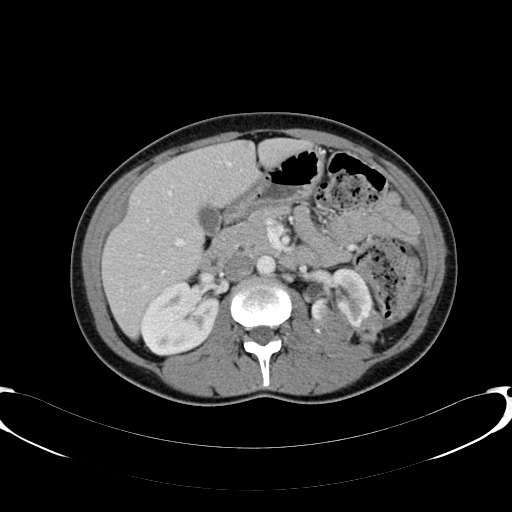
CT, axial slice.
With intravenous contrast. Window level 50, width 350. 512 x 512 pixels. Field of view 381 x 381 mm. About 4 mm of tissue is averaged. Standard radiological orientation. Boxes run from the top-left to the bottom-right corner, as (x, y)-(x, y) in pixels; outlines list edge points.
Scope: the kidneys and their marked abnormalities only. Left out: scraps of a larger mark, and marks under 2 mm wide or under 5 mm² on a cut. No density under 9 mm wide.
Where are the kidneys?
Right kidney tissue: outline (181, 283) (188, 284) (189, 288) (193, 289) (196, 295) (200, 298) (216, 299) (218, 302) (218, 311) (215, 316) (210, 333) (206, 339) (201, 343) (191, 349) (186, 350) (185, 352) (170, 355) (158, 355) (158, 353) (152, 352) (153, 350) (145, 341) (143, 337) (142, 322) (149, 305) (165, 290), cut through its interpolar region. Left kidney tissue: outline (341, 269) (350, 269) (358, 274) (366, 284) (369, 291) (369, 295) (371, 296) (371, 307) (368, 313) (357, 326) (350, 324) (338, 312) (329, 314) (319, 320) (312, 319) (312, 310) (314, 304) (319, 299) (325, 298) (328, 307) (333, 311) (338, 307) (341, 298) (348, 291) (348, 290) (344, 286) (339, 286) (334, 282) (335, 273).
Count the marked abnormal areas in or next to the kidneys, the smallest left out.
One.
- 54 x 26 mm abnormality of the left kidney, posterior part, at (310, 311)-(385, 345); about 60 HU inside, hypodense to the adjacent parenchyma (140 HU).
The right kidney shows no marked abnormality here.